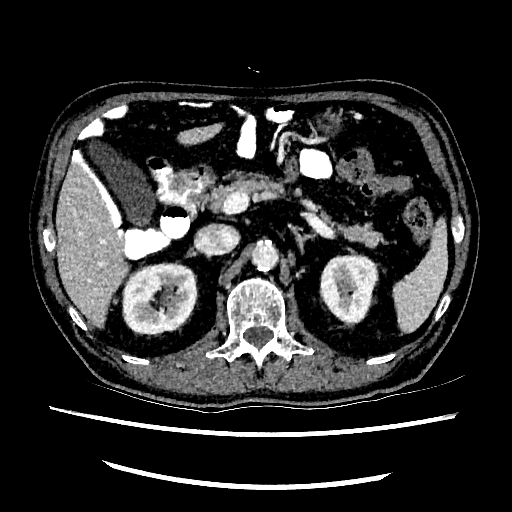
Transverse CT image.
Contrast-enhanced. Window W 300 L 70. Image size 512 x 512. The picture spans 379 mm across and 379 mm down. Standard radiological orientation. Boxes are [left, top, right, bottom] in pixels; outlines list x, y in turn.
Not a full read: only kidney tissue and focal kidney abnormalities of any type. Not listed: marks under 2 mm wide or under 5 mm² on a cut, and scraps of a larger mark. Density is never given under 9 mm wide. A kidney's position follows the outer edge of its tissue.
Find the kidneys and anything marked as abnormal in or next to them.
The right renal parenchyma is at [121, 261, 199, 336]; the slice crosses its upper third. The left renal parenchyma is at [318, 253, 380, 325]; the slice crosses its upper third.
No focal abnormality is marked in either kidney on this image.